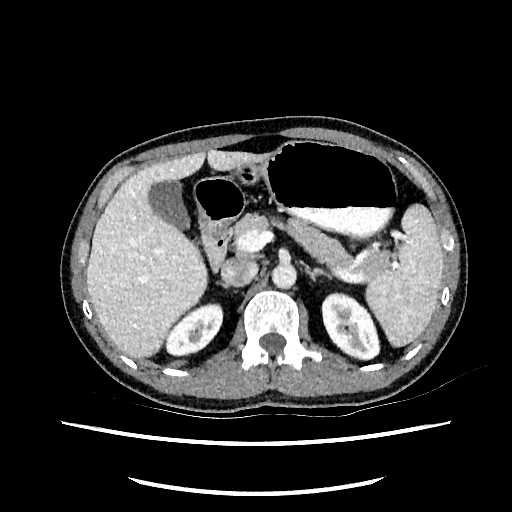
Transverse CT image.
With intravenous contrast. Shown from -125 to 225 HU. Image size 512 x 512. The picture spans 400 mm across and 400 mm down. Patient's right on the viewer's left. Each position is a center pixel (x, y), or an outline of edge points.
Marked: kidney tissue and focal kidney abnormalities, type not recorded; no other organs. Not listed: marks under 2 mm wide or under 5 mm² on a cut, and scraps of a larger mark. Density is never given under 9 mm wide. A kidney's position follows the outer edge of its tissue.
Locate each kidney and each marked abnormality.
Right kidney tissue: outline (208, 304) (217, 304) (220, 306) (222, 310) (221, 326) (215, 337) (199, 351) (192, 354) (184, 356) (176, 356) (171, 354) (167, 348) (167, 340) (175, 326) (194, 310); the slice crosses its upper pole. Left kidney tissue: outline (334, 294) (345, 294) (352, 297) (359, 302) (370, 315) (375, 325) (379, 344) (379, 352) (371, 357) (373, 359) (359, 360) (345, 353) (337, 347) (328, 333) (323, 319) (323, 304) (329, 296), at the level of its upper pole.
No focal abnormality is marked in either kidney on this image.